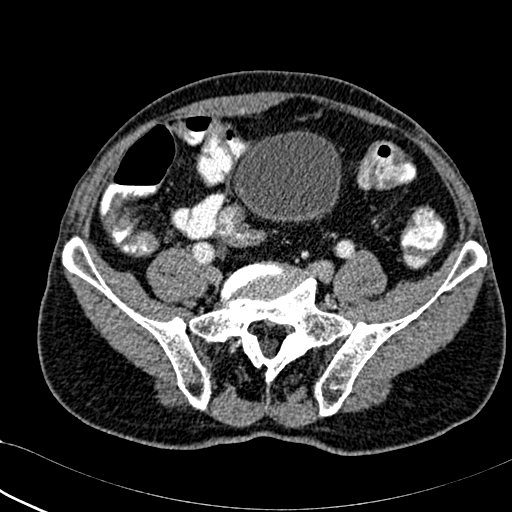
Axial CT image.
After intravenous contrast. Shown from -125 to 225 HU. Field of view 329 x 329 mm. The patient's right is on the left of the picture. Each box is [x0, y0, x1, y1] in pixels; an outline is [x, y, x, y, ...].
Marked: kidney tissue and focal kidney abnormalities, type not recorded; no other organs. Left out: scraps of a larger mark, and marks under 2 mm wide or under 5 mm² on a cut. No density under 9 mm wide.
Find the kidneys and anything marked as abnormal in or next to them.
The slice lies below the level of the kidney, by roughly 7 cm; no kidney tissue is cut.